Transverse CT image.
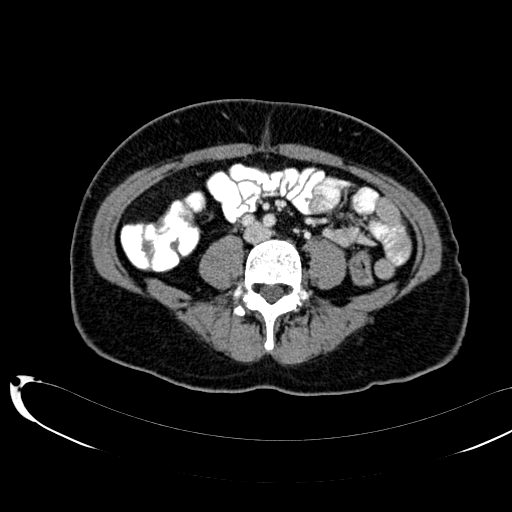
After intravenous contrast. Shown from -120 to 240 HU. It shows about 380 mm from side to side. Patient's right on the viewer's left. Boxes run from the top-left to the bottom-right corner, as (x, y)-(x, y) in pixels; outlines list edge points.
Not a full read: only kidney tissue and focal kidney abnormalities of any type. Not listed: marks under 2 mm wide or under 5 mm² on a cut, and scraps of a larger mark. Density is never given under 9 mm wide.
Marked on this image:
The slice lies below the level of the kidneys, by less than 3 cm; no kidney tissue is cut.